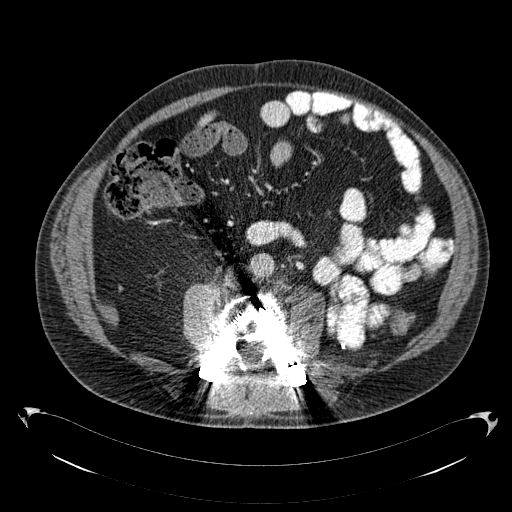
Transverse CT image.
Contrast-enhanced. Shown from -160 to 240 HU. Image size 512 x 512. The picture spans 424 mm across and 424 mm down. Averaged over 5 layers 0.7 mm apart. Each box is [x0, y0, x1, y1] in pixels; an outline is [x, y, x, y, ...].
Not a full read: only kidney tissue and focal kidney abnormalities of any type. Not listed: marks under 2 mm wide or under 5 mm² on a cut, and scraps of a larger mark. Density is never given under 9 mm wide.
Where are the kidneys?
The slice lies below the level of the kidney, by less than 3 cm; no kidney tissue is cut.
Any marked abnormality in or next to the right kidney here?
No.
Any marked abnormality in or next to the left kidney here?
No.